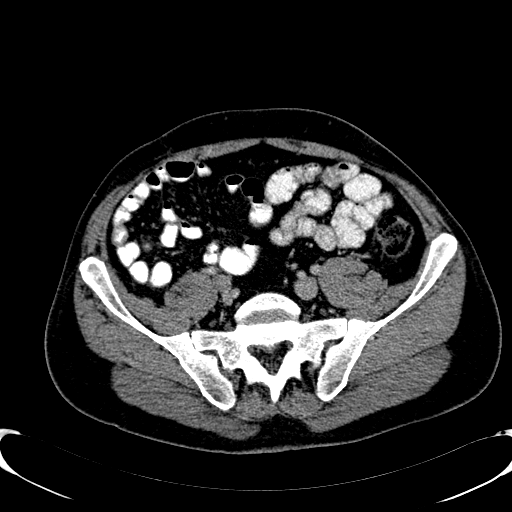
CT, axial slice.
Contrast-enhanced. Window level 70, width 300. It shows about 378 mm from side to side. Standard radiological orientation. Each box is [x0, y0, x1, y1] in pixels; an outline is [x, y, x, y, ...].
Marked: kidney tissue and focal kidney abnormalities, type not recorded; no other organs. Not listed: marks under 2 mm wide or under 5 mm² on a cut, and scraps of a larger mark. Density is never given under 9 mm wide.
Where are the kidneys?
The slice lies below the level of the kidney, by about 5 cm; no kidney tissue is cut.
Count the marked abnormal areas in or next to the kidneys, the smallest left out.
None.